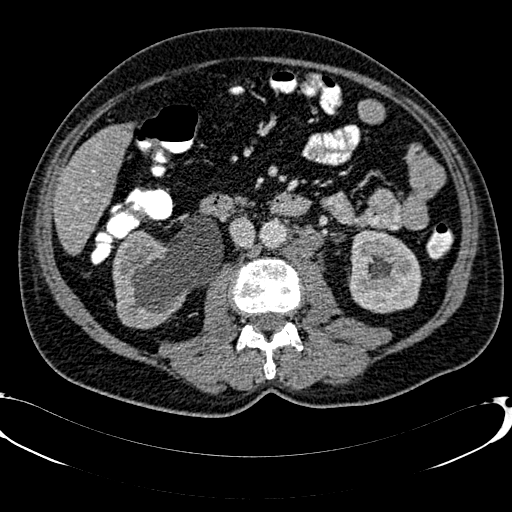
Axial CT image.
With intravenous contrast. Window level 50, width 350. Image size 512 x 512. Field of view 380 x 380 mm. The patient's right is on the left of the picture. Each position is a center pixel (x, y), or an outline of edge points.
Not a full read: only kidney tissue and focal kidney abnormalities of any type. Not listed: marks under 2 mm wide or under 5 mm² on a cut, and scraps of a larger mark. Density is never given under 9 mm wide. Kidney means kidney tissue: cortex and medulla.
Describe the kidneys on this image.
Right kidney tissue: outline (139, 232) (144, 232) (150, 235) (159, 242) (162, 254) (159, 258) (147, 261) (136, 268) (136, 275) (129, 282) (129, 291) (141, 303) (153, 307) (160, 307) (176, 299) (183, 301) (179, 305) (176, 312) (168, 320) (160, 325) (156, 325) (150, 328) (135, 327) (123, 322) (120, 319) (117, 310) (117, 295) (113, 278) (113, 262) (115, 261) (121, 246) (128, 238). Left kidney tissue: outline (364, 230) (387, 233) (390, 236) (402, 241) (414, 253) (419, 263) (420, 273) (422, 274) (422, 286) (420, 287) (418, 300) (411, 309) (393, 311) (392, 313) (373, 313) (372, 311) (362, 309) (354, 302) (352, 296) (350, 295) (349, 288) (350, 275) (352, 274) (352, 261) (350, 260) (350, 257) (352, 256) (354, 237), at the level of its lower pole.
No focal abnormality is marked in either kidney on this image.